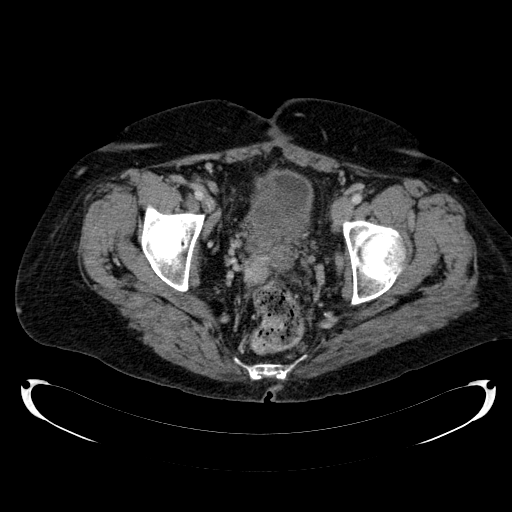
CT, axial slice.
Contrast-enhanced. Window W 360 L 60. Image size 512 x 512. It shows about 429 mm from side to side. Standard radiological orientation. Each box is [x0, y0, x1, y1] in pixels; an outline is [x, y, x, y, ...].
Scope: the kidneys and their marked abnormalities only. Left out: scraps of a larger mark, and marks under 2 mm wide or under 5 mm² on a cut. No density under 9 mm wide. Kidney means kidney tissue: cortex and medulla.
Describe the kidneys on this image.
This slice is roughly 15 cm below the level of the kidney and shows no kidney.